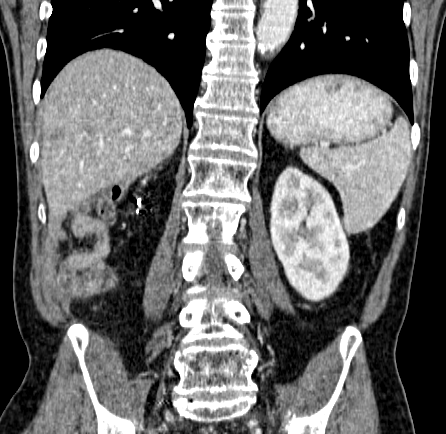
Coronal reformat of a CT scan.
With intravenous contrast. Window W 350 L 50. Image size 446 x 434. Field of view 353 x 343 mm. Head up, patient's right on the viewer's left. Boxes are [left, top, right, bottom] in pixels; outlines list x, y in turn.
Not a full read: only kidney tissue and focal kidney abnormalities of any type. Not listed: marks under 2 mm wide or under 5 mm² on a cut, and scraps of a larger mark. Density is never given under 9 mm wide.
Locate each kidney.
No right kidney on this image. Left kidney tissue: outline [288, 167, 295, 167, 297, 169, 300, 169, 324, 186, 324, 188, 332, 197, 334, 207, 336, 209, 339, 220, 347, 237, 348, 249, 350, 251, 350, 261, 348, 263, 346, 275, 338, 285, 336, 290, 330, 296, 327, 296, 322, 300, 309, 300, 290, 283, 283, 263, 280, 260, 275, 250, 274, 244, 272, 242, 272, 198, 274, 196, 276, 183, 285, 169].
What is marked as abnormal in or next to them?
The left kidney shows no marked abnormality here.